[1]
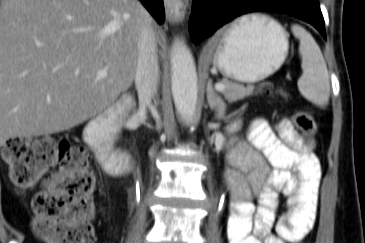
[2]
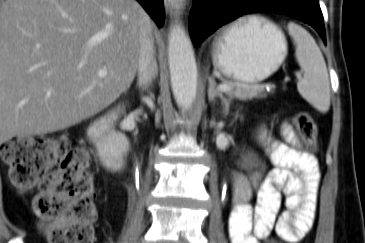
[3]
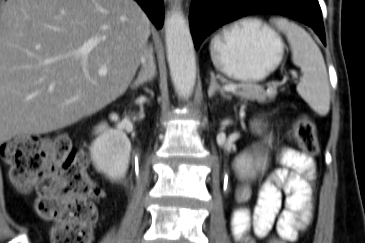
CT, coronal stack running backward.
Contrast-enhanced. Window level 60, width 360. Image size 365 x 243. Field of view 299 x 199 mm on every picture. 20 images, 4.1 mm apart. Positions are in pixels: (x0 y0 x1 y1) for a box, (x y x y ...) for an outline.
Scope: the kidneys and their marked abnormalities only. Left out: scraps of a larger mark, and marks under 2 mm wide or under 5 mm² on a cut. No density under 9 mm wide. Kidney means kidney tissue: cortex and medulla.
Right kidney: first seen on image 2. Left kidney: first seen on image 3. Image 2: right kidney (97 130 129 169). No focal lesion is marked on images 1 to 3.
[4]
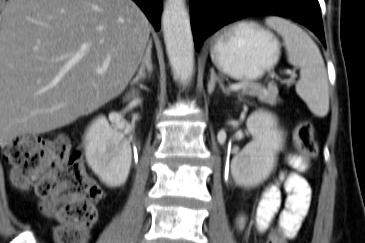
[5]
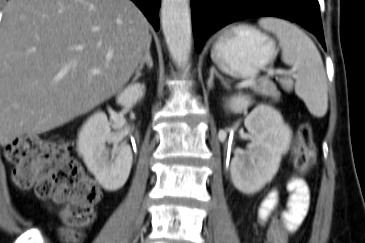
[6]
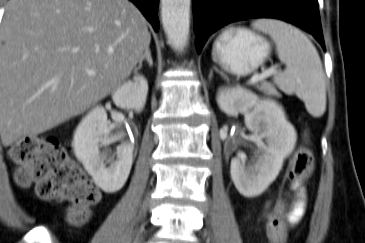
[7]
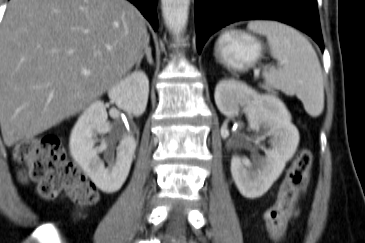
On image 4, right kidney (83 115 133 190) and left kidney (229 108 287 190). No focal lesion is marked on images 4 to 7.
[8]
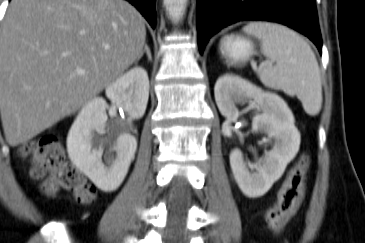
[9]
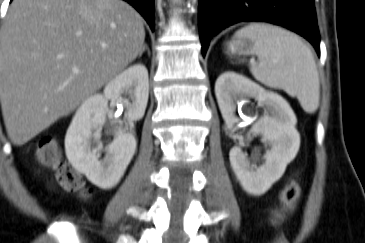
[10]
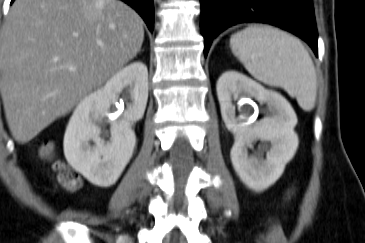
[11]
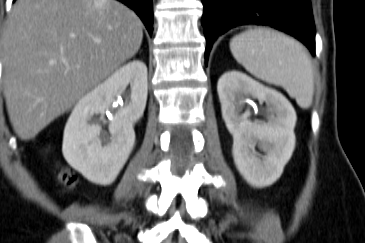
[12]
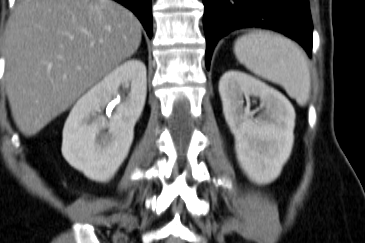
On image 12, right kidney (60 57 148 184) and left kidney (217 68 297 186). No focal lesion is marked on images 8 to 12.
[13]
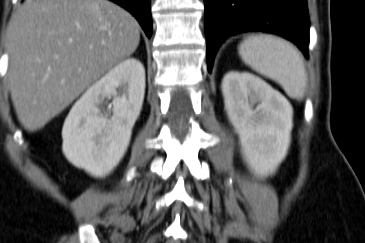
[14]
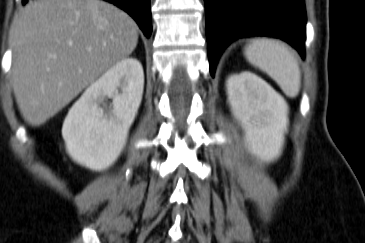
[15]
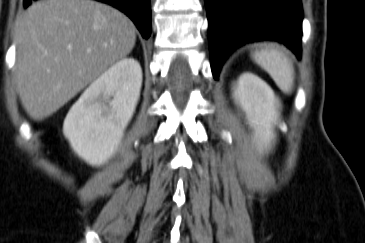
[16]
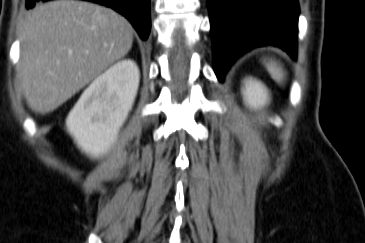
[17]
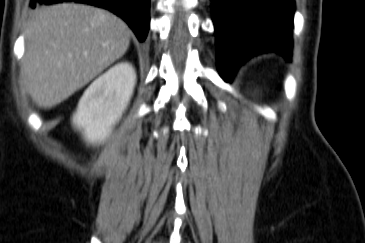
Image 16: right kidney (65 57 141 159) and left kidney (240 77 272 121). Images 13 to 17: no focal lesion recorded. The left kidney ends on image 16.
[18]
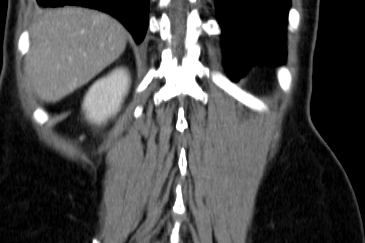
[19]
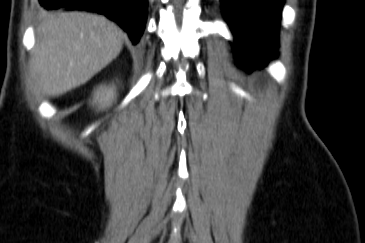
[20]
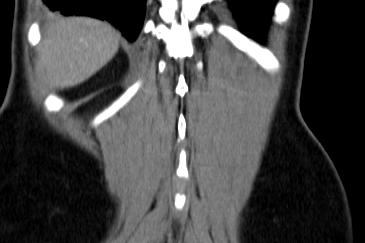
No focal lesion is marked on images 18 to 20. Right kidney: last seen on image 19.
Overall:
The right kidney measures about 11.5 cm from pole to pole (tissue volume about 190 mL), with no marked focal lesions.
Left kidney: about 11 cm long, about 150 mL of kidney tissue, no marked focal lesions.